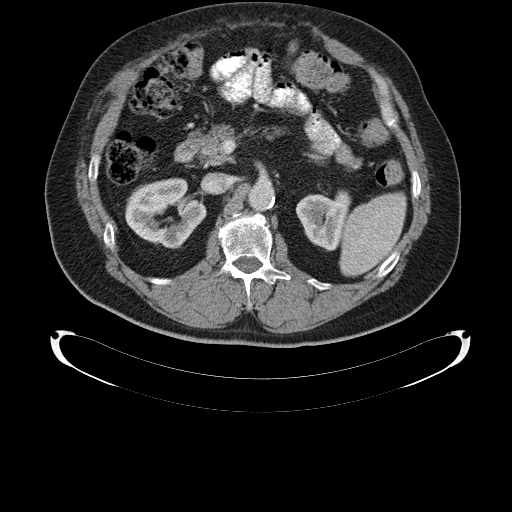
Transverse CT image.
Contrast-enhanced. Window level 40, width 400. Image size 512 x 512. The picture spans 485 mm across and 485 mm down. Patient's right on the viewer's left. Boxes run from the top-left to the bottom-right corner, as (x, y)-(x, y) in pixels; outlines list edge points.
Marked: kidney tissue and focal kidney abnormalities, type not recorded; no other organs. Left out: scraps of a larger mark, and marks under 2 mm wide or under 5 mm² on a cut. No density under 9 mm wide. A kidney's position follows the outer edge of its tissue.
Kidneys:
Right kidney tissue: outline (172, 179) (183, 180) (187, 185) (187, 190) (179, 204) (172, 205) (161, 210) (154, 217) (153, 221) (156, 227) (160, 229) (167, 229) (163, 237) (168, 243) (174, 245) (178, 241) (177, 230) (175, 226) (182, 221) (182, 219) (179, 216) (182, 206) (192, 201) (198, 201) (197, 202) (199, 204) (202, 204) (206, 209) (206, 214) (203, 221) (196, 227) (182, 246) (179, 248) (166, 248) (142, 238) (130, 227) (127, 221) (127, 208) (132, 195) (136, 191) (148, 185). Left kidney tissue: (294, 189)-(352, 252), at the level of its upper pole.
| Finding | Site and notes | Size | Density | Location |
|---|---|---|---|---|
| focal abnormality, right kidney | posterior part | 17 x 15 mm | average density 40 HU, darker than the nearby kidney tissue (about 110 HU) | (162, 227)-(179, 246) |
The left kidney shows no marked focal abnormality here.